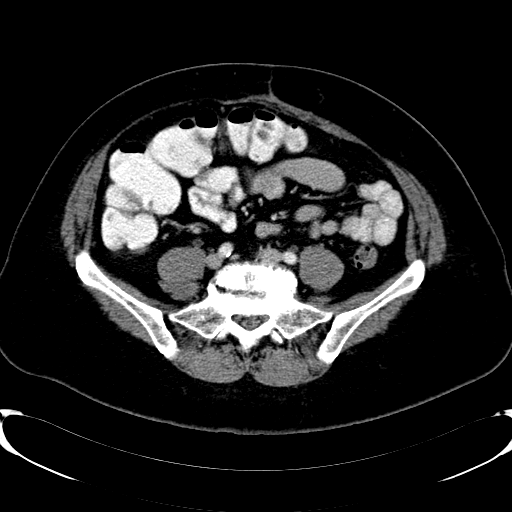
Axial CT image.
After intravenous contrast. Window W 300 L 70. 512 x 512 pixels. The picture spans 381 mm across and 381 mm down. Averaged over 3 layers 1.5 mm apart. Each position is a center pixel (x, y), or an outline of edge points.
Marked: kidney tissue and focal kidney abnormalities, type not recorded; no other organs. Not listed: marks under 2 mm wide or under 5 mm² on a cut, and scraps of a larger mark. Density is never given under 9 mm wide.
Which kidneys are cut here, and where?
No kidney is on this slice, which lies about 4 cm below the level of the kidneys.
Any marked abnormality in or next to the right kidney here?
No.
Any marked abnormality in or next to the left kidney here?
No.